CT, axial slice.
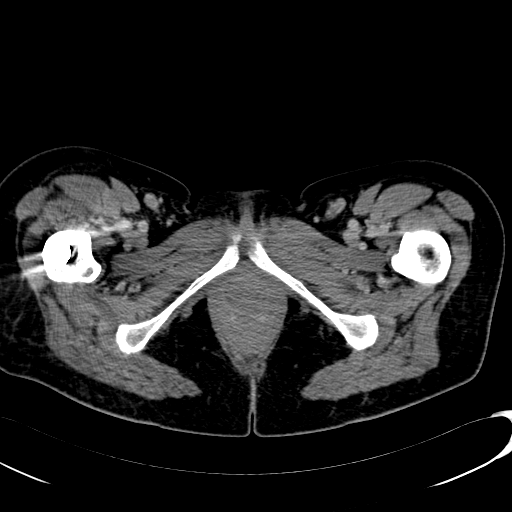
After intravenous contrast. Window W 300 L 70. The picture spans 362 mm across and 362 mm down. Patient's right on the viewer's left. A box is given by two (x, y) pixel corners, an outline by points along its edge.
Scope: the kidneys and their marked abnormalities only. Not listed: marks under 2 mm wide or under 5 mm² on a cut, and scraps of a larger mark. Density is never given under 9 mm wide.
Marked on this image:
This slice is roughly 24 cm below the level of the kidneys and shows no kidney.